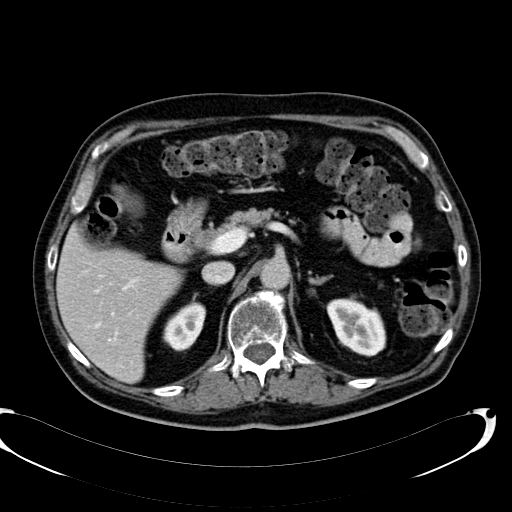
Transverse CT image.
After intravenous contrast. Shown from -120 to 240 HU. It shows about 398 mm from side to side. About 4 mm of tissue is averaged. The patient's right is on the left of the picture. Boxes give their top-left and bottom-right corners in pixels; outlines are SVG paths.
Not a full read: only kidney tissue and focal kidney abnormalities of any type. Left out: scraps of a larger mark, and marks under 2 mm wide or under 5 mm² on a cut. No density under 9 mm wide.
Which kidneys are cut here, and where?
The right renal parenchyma is at x1=162 y1=302 x2=206 y2=352; the slice crosses its upper pole. The left renal parenchyma is at x1=325 y1=297 x2=388 y2=359, at the level of its upper pole.
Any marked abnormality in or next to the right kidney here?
No. No focal abnormality is recorded in the right kidney on this cut.
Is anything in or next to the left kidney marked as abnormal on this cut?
No. No focal abnormality is recorded in the left kidney on this cut.